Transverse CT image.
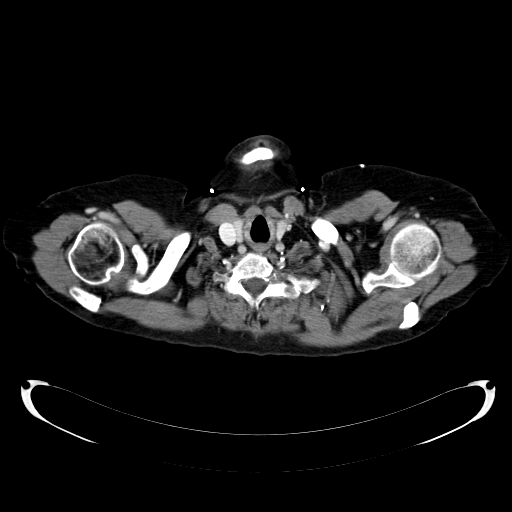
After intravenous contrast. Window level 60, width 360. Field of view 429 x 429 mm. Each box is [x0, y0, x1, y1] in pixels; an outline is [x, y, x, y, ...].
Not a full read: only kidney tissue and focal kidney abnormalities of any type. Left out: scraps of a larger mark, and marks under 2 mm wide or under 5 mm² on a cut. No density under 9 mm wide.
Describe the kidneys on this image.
No kidney is on this slice, which lies about 24 cm above the level of the kidney.